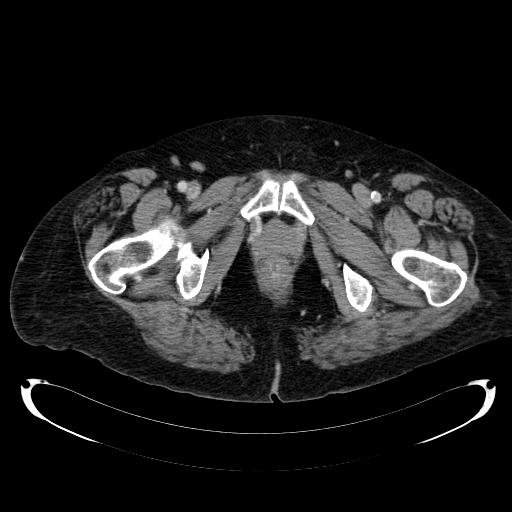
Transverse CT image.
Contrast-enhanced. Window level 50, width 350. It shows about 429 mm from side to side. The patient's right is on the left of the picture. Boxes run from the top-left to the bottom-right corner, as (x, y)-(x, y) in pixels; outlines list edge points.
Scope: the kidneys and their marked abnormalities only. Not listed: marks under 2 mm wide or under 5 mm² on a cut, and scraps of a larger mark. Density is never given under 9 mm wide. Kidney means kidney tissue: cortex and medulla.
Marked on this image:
The slice lies below the level of the kidney, by about 19 cm; no kidney tissue is cut.